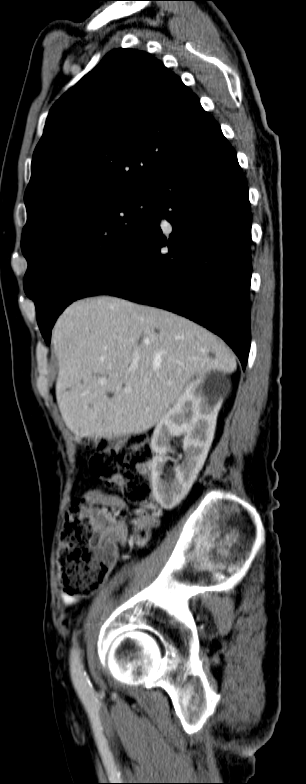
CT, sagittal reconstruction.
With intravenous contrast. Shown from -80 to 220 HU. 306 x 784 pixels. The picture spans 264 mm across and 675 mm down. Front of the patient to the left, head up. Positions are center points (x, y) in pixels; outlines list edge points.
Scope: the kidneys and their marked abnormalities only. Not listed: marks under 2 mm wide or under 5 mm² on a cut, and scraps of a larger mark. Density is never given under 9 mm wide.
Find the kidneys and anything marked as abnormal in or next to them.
Right kidney tissue: outline (201, 376) (204, 381) (198, 388) (197, 391) (200, 391) (201, 394) (204, 396) (205, 402) (208, 406) (213, 407) (220, 398) (223, 398) (224, 402) (219, 411) (212, 446) (209, 451) (208, 457) (205, 460) (203, 468) (198, 475) (198, 479) (191, 487) (187, 496) (181, 503) (176, 507) (166, 510) (163, 507) (161, 507) (152, 496) (152, 490) (150, 485) (151, 470) (149, 467) (149, 461) (155, 455) (150, 445) (152, 434) (156, 423) (175, 403) (185, 388).
- Abnormality of the right kidney, posterior upper third, 33 x 28 mm, at center (214, 389); average density 10 HU, lower than the kidney tissue beside it (about 105 HU).